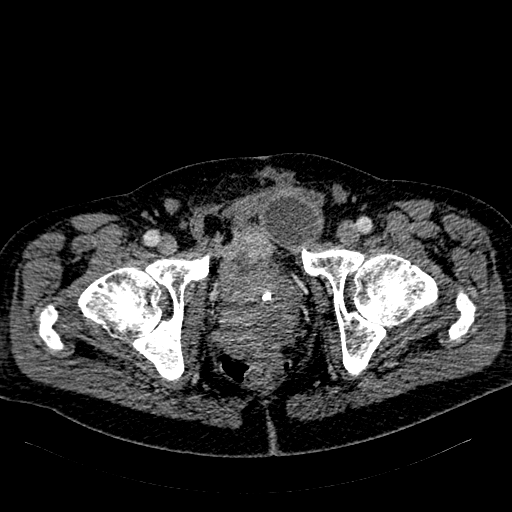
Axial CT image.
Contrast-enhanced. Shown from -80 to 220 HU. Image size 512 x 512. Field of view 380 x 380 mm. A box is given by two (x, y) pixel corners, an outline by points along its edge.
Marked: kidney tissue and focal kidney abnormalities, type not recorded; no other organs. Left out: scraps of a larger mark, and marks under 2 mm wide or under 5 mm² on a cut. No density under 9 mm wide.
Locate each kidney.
The slice lies below the level of the kidneys, by about 17 cm; no kidney tissue is cut.
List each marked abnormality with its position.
None.